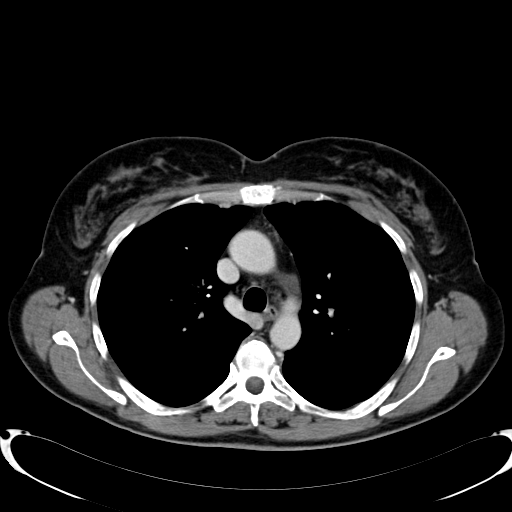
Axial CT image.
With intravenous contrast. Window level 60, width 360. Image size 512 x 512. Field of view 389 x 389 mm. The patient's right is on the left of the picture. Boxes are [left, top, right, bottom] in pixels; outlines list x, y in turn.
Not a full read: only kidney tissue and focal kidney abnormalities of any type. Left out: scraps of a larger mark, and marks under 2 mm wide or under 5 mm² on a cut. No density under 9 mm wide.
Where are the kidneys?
This slice is about 16 cm above the level of the kidneys and shows no kidney.
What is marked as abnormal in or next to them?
None.